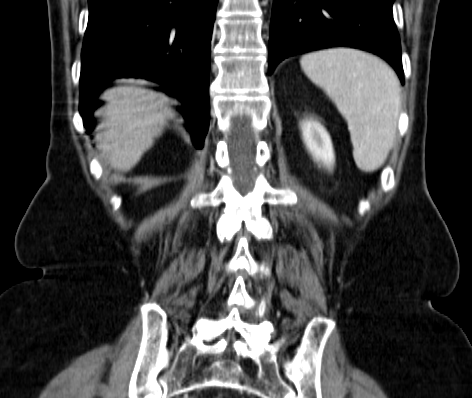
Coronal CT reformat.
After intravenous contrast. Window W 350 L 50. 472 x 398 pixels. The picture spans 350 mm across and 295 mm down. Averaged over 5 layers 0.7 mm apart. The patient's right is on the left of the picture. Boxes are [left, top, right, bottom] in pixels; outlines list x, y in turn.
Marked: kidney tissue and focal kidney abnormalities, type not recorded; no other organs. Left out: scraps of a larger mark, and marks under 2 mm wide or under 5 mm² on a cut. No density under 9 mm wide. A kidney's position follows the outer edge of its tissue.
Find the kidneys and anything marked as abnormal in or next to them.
The right kidney is not seen on this cut. Left kidney [298, 115, 337, 172].
No focal abnormality is marked in the left kidney on this image.